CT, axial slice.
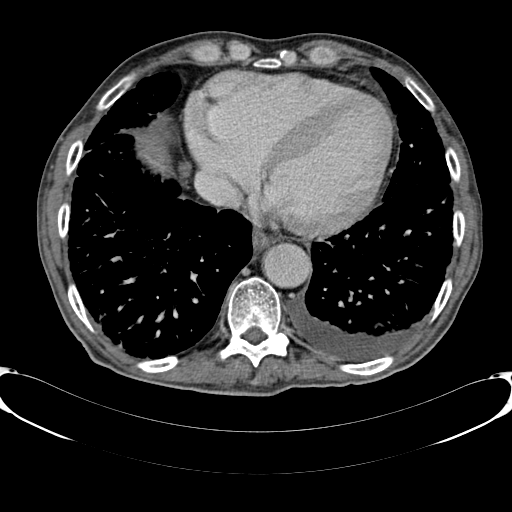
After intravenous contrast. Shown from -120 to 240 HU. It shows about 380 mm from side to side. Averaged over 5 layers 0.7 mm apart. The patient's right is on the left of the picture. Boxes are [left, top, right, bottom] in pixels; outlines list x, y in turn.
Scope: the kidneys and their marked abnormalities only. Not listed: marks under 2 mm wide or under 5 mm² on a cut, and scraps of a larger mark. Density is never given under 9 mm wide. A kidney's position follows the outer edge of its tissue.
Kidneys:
This slice is about 5 cm above the level of the kidneys and shows no kidney.